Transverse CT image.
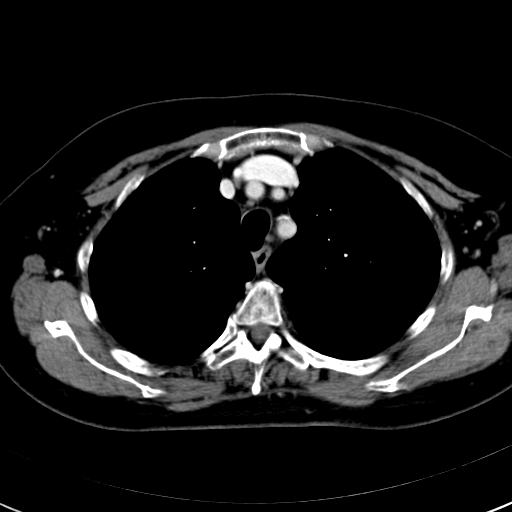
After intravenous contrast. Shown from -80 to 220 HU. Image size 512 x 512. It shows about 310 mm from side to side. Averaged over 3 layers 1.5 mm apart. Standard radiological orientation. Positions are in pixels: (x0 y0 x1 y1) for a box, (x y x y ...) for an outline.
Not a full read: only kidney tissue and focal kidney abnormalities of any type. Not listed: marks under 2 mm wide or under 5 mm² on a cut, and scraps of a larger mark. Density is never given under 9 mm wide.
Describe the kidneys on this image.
The slice lies above the level of the kidneys, by roughly 19 cm; no kidney tissue is cut.